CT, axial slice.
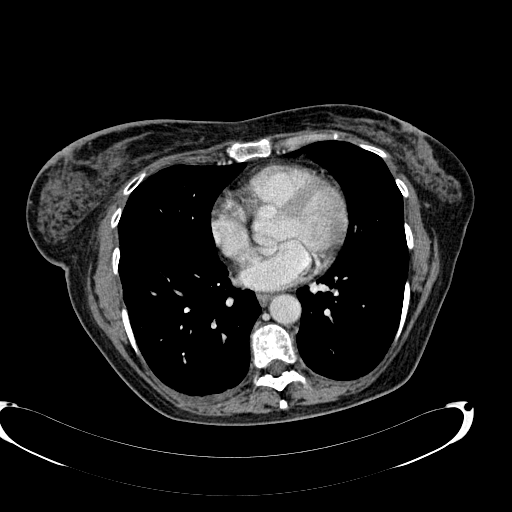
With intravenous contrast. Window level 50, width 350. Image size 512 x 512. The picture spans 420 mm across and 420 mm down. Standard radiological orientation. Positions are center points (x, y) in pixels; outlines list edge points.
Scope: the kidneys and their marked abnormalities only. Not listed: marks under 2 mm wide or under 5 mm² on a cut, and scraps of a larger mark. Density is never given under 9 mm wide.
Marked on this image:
No kidney is on this slice, which lies roughly 9 cm above the level of the kidneys.